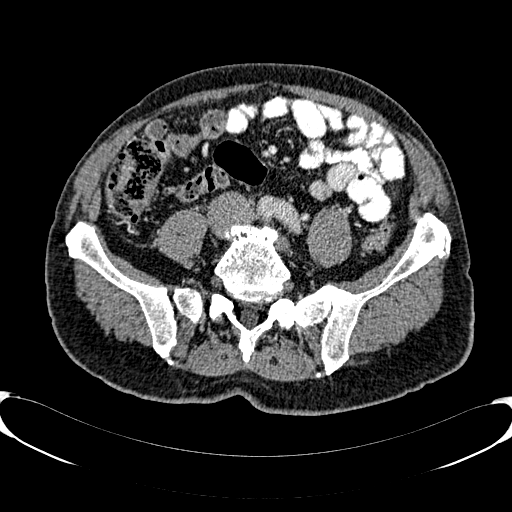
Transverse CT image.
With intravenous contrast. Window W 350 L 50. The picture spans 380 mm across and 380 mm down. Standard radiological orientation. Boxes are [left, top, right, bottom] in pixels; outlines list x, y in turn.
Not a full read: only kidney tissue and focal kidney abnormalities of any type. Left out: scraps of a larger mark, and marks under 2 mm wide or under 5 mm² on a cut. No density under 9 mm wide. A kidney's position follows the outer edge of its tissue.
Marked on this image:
No kidney is on this slice, which lies about 4 cm below the level of the kidneys.